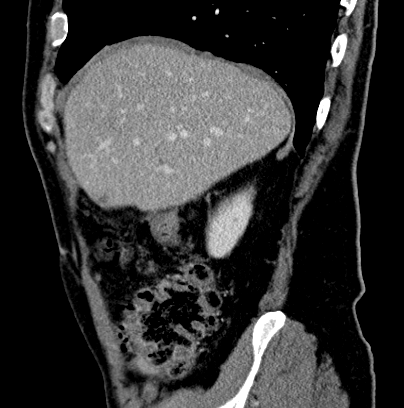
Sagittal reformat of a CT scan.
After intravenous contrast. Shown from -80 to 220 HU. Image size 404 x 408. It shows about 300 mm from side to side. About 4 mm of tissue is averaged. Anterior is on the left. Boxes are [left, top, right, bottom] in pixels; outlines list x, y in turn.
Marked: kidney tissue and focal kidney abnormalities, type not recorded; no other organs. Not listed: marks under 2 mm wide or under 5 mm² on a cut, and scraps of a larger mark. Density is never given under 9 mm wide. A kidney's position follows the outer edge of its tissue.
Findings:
Right kidney tissue: [204, 192, 255, 260].